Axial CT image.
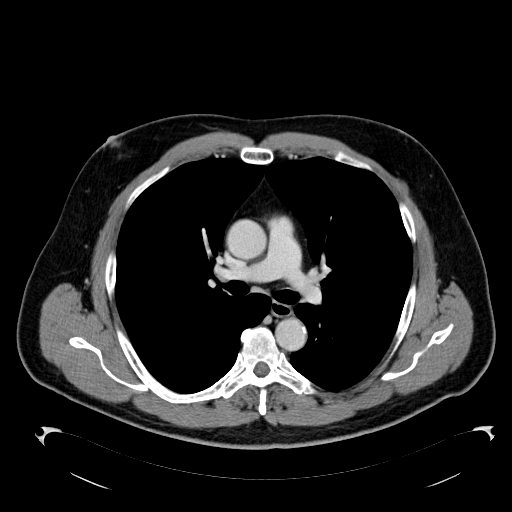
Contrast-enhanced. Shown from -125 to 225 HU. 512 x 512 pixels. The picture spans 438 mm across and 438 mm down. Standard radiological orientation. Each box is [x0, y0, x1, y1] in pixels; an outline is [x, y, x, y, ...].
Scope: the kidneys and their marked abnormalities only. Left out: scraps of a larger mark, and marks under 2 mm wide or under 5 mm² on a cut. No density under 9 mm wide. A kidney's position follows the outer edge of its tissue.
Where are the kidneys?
The slice lies above the level of the kidneys, by about 17 cm; no kidney tissue is cut.
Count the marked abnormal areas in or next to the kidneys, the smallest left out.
None.